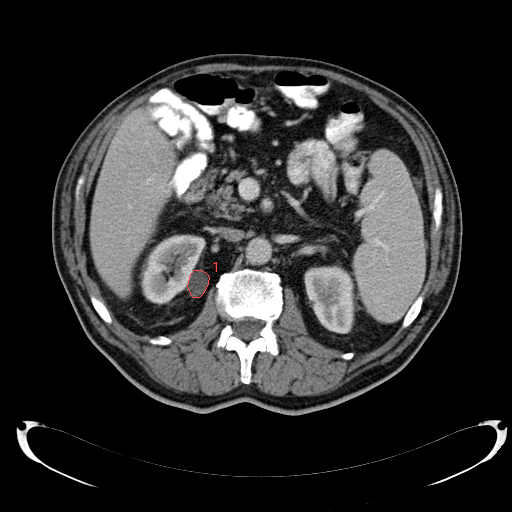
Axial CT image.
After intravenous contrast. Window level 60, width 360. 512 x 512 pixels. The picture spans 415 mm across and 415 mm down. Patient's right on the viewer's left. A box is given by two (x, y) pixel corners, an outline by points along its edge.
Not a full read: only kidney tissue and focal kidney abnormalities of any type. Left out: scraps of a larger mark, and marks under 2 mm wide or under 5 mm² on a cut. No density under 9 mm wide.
Right kidney tissue: outline (173, 236) (193, 236) (201, 238) (204, 242) (206, 240) (204, 257) (194, 270) (187, 285) (181, 292) (169, 301) (167, 301) (166, 303) (157, 304) (150, 302) (145, 294) (143, 287) (142, 276) (144, 262) (153, 248) (158, 243) (164, 239); the slice crosses its upper third. Left kidney tissue: (303, 264)-(356, 336); the slice crosses its upper third.
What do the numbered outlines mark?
1. The right kidney has an abnormality of 2.0 x 1.4 cm, posteromedial part, attenuation near 10 HU, close to water in density.
Marked but not outlined on the picture:
Abnormality of the left kidney, at (309, 300)-(315, 308); under 5 mm on this cut.